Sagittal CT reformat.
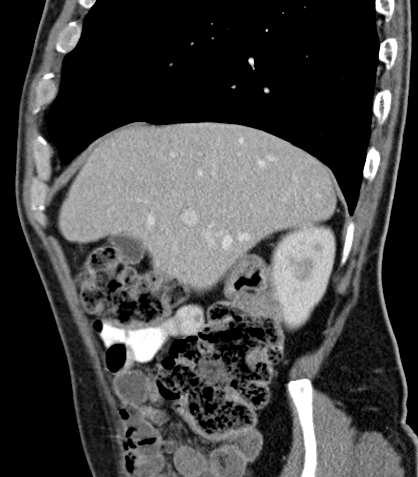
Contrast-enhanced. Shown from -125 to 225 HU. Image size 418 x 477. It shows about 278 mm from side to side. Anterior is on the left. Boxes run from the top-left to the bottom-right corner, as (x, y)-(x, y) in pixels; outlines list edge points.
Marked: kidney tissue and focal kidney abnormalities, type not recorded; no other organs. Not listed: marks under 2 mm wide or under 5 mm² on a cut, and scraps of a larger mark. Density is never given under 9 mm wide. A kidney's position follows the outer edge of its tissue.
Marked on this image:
Right kidney tissue: (269, 224)-(337, 329).
The right kidney shows no marked focal lesion here.